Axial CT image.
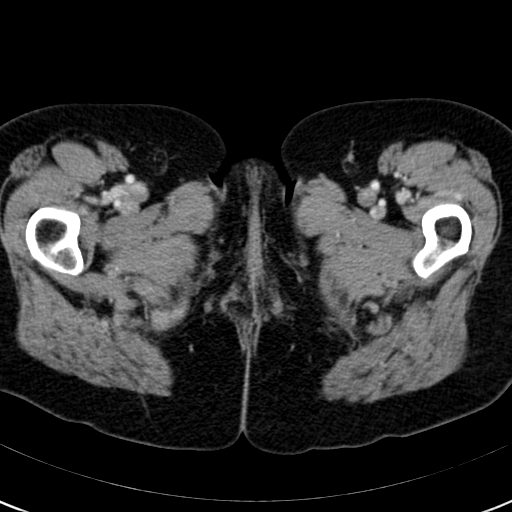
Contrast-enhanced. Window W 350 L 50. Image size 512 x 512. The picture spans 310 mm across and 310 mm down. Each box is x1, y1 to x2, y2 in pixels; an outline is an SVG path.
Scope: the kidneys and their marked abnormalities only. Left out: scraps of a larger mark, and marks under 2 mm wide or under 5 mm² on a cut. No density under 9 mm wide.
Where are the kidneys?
The slice lies below the level of the kidneys, by roughly 26 cm; no kidney tissue is cut.
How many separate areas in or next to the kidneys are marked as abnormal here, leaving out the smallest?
None.